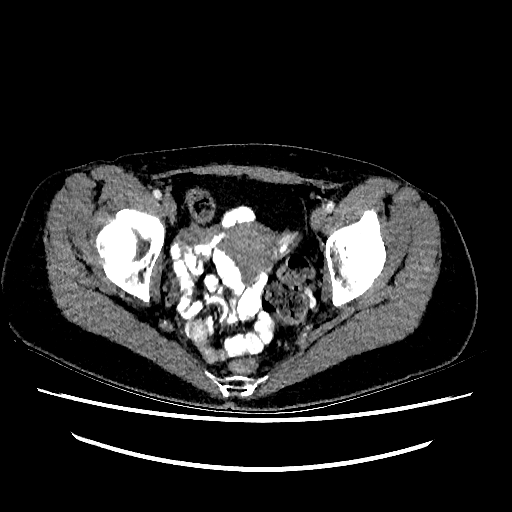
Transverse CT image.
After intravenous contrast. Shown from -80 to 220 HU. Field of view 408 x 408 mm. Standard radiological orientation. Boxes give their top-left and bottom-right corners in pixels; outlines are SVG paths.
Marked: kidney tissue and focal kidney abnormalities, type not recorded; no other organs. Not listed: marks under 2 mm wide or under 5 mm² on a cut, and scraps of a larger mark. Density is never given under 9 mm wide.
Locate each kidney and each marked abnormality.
This slice is about 17 cm below the level of the kidneys and shows no kidney.